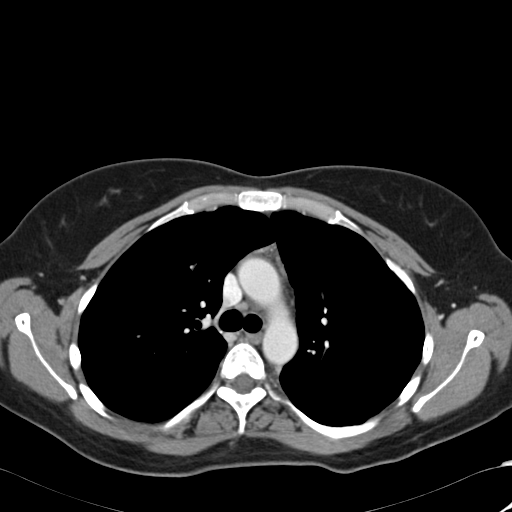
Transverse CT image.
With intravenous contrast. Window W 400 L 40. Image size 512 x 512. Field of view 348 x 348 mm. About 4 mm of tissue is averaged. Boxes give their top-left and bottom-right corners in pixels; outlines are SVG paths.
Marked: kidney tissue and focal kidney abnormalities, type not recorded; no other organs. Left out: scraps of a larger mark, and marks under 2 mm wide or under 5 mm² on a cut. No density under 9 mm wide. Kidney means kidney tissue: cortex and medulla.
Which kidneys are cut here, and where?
No kidney is on this slice, which lies roughly 17 cm above the level of the kidneys.
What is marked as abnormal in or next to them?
None.